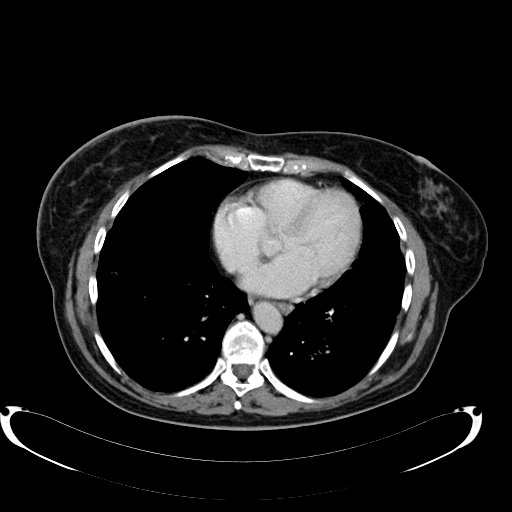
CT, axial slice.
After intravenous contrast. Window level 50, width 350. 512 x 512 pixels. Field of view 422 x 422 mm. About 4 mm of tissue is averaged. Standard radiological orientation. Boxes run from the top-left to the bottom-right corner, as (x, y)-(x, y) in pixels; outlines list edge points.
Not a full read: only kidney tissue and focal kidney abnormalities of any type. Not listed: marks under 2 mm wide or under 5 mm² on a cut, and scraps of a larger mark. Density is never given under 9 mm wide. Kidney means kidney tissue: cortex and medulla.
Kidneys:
The slice lies above the level of the kidneys, by about 8 cm; no kidney tissue is cut.